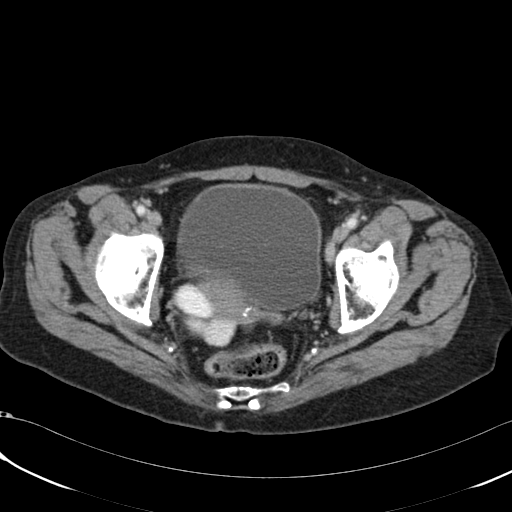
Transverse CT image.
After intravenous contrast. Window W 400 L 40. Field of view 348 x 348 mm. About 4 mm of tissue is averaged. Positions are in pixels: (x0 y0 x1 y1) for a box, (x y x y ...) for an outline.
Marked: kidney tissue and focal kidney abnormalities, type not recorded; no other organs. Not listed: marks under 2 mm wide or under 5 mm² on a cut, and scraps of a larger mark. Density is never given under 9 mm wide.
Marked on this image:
This slice is about 13 cm below the level of the kidneys and shows no kidney.